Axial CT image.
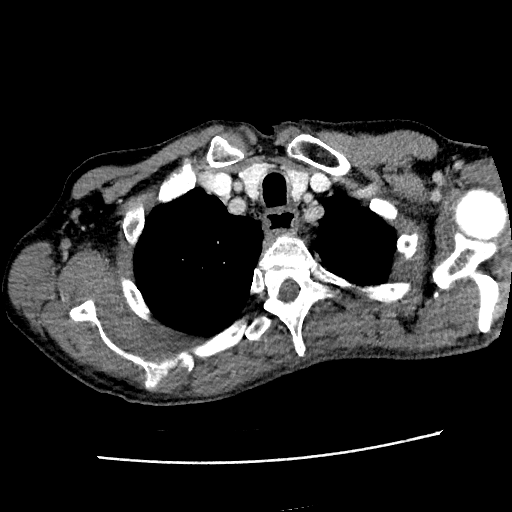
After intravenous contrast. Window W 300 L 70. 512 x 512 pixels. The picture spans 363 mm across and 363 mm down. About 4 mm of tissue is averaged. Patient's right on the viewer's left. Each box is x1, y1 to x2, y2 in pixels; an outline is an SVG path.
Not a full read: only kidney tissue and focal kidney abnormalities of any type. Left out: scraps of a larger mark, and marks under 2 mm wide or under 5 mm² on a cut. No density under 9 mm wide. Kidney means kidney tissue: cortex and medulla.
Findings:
The slice lies above the level of the kidneys, by roughly 20 cm; no kidney tissue is cut.